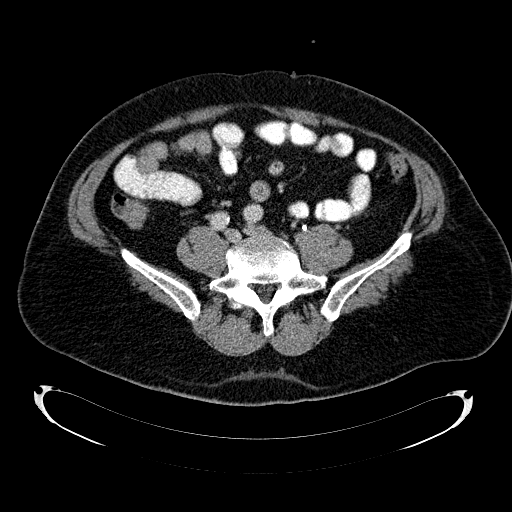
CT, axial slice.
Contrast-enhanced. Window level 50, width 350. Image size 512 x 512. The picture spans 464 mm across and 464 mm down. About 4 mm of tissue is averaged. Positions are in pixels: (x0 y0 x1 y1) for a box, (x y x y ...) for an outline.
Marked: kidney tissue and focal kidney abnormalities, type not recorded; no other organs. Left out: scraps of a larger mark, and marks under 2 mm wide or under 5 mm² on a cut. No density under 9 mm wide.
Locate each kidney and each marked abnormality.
This slice is roughly 5 cm below the level of the kidneys and shows no kidney.